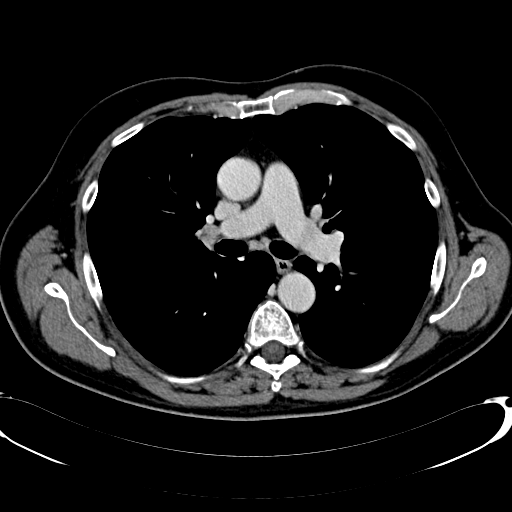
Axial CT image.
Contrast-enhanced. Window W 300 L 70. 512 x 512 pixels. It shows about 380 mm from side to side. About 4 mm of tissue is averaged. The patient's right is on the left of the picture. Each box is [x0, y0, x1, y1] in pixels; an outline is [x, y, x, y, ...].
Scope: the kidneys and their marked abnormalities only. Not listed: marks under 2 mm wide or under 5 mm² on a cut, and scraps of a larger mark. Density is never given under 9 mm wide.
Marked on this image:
The slice lies above the level of the kidneys, by roughly 14 cm; no kidney tissue is cut.